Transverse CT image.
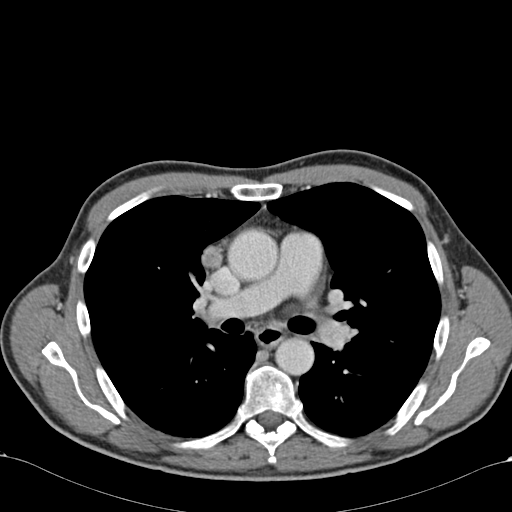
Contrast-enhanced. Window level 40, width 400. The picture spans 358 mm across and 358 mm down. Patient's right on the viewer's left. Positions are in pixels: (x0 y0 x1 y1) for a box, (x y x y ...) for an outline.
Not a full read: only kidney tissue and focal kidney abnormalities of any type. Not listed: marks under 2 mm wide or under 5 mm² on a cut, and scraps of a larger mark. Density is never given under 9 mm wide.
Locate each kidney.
No kidney is on this slice, which lies roughly 16 cm above the level of the kidney.
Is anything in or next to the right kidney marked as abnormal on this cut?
No.
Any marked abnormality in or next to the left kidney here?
No.